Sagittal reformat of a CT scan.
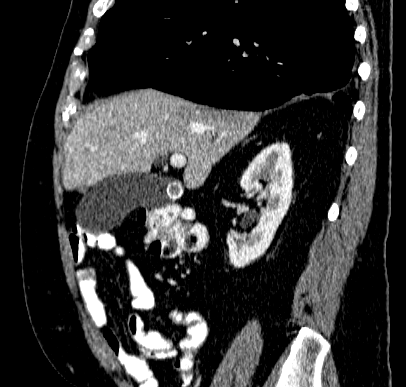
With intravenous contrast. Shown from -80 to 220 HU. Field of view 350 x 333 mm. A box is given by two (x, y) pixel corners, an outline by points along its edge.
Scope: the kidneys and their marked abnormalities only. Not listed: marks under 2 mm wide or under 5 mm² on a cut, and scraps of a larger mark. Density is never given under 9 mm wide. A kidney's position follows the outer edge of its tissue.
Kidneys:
The right renal parenchyma is at (226, 139)-(295, 270).
No focal abnormality is marked in the right kidney on this image.